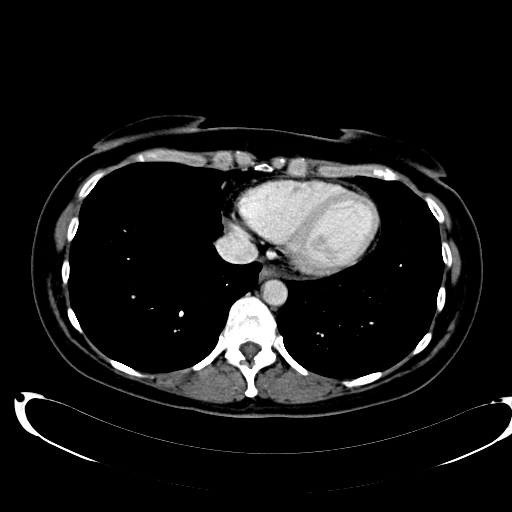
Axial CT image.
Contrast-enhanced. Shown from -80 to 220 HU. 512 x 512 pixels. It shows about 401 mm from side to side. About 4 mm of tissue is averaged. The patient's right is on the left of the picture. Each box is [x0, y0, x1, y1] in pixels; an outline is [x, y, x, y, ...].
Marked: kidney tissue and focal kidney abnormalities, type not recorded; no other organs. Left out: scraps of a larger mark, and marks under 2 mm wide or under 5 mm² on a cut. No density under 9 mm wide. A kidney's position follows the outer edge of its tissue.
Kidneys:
This slice is roughly 7 cm above the level of the kidneys and shows no kidney.